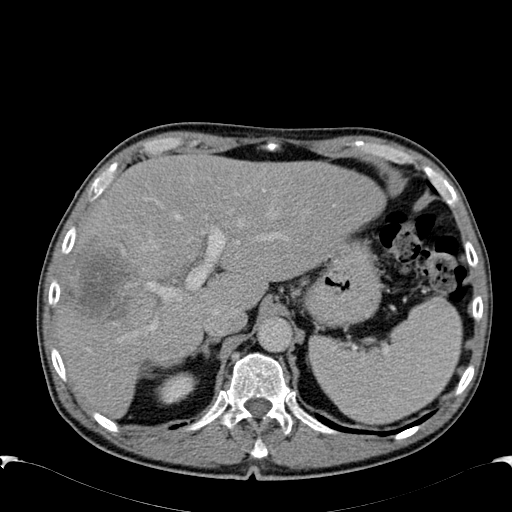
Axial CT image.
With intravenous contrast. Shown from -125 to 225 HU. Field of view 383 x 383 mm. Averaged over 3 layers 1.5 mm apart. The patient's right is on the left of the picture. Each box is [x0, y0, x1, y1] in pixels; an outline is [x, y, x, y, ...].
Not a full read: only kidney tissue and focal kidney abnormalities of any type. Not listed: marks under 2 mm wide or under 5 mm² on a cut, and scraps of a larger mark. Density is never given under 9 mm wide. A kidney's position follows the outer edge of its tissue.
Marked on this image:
The right renal parenchyma is at [157, 370, 196, 406], at the level of its upper pole. No left kidney on this image.
No focal abnormality is marked in the right kidney on this image.